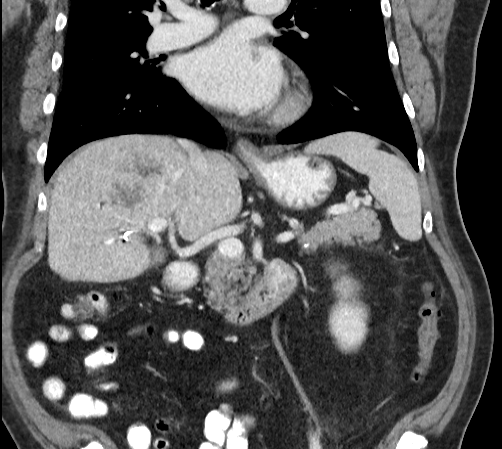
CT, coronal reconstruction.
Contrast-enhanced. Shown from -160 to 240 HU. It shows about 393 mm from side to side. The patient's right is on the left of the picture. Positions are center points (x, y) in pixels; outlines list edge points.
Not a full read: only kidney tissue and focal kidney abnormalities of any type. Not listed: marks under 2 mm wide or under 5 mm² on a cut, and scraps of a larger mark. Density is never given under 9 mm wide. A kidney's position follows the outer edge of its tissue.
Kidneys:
No right kidney on this image. Left kidney tissue: in two parts, outline (342, 305) (358, 307) (362, 310) (365, 329) (363, 339) (356, 349) (348, 349) (346, 347) (343, 347) (335, 338) (334, 328) (331, 324) (331, 319) (336, 309) and outline (340, 280) (350, 280) (355, 285) (351, 291) (346, 293) (341, 293) (336, 284).
No focal abnormality is marked in the left kidney on this image.